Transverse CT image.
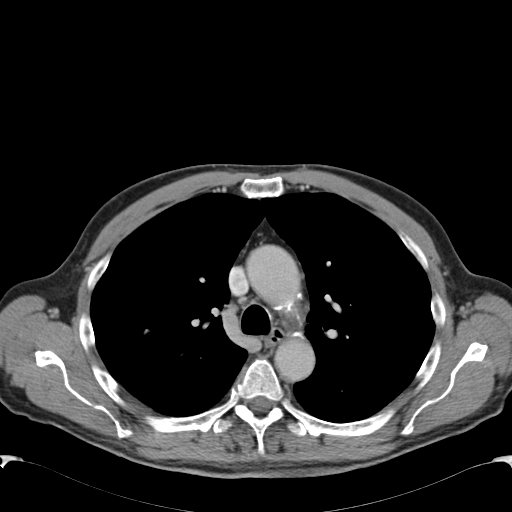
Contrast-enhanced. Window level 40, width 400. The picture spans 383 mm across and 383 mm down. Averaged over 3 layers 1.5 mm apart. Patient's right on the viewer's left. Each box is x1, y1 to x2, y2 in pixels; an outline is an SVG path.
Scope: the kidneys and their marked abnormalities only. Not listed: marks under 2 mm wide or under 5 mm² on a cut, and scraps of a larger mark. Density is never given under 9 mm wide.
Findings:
The slice lies above the level of the kidneys, by roughly 17 cm; no kidney tissue is cut.